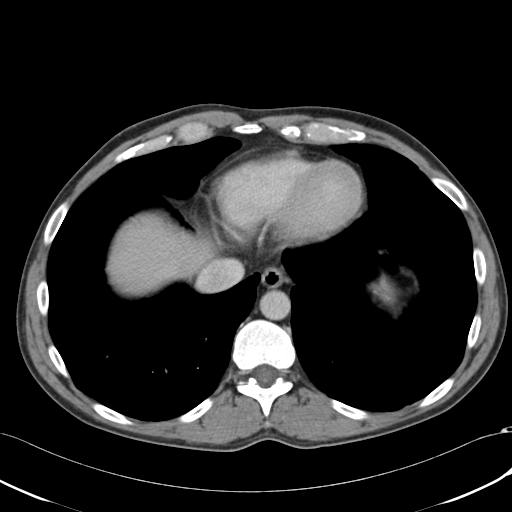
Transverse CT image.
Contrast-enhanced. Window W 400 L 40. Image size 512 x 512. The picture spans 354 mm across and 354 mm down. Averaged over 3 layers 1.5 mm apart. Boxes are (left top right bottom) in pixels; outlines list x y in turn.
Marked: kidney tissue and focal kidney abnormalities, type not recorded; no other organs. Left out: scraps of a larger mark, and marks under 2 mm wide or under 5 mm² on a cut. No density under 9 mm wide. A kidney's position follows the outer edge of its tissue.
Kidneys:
No kidney is on this slice, which lies roughly 6 cm above the level of the kidneys.